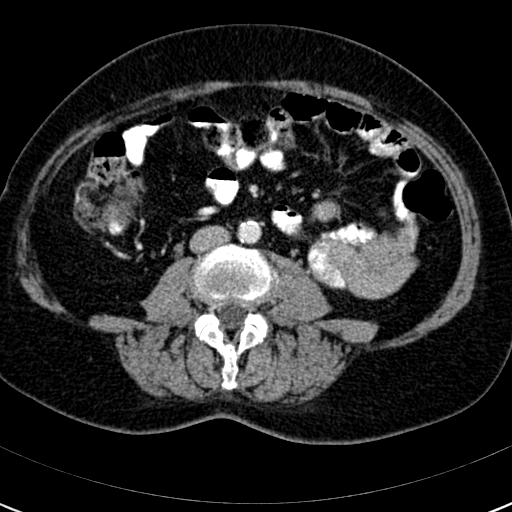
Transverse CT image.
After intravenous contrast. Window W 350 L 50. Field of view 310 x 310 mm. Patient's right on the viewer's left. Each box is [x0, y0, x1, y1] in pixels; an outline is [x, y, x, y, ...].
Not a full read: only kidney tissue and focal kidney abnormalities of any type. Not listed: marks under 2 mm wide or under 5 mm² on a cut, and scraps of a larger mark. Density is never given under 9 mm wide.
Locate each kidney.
The slice lies below the level of the kidneys, by less than 3 cm; no kidney tissue is cut.
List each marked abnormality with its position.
None.